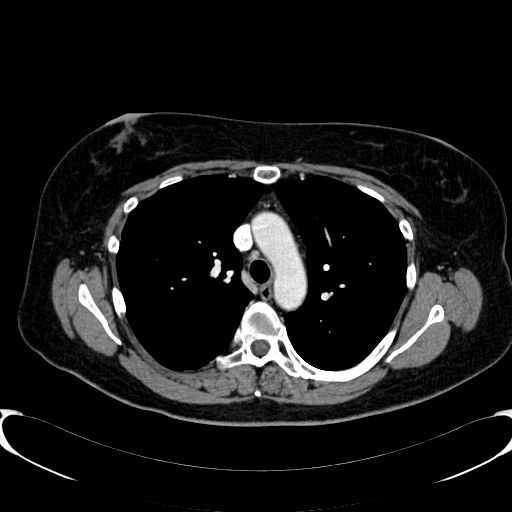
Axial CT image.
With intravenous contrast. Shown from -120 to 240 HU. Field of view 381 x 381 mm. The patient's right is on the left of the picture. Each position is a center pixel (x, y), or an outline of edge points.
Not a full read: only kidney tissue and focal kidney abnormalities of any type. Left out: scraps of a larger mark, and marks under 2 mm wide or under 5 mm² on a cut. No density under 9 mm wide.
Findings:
This slice is roughly 19 cm above the level of the kidneys and shows no kidney.